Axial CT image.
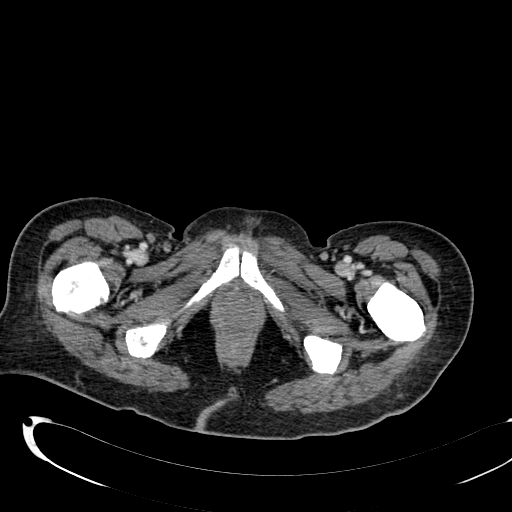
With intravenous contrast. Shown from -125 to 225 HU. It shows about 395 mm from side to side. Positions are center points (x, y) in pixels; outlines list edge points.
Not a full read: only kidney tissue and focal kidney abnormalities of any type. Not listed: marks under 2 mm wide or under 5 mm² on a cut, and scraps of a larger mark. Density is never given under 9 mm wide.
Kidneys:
This slice is about 18 cm below the level of the kidneys and shows no kidney.